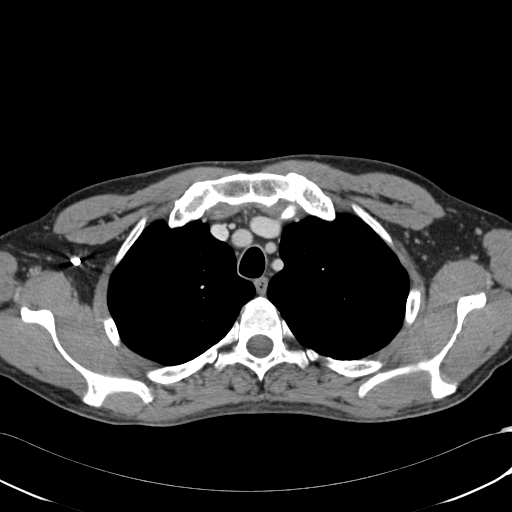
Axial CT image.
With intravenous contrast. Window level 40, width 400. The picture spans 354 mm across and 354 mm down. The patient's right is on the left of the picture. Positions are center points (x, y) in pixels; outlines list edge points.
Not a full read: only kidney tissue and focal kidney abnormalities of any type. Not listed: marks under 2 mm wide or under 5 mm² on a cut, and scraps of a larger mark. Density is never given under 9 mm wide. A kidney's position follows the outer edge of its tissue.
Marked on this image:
No kidney is on this slice, which lies roughly 25 cm above the level of the kidneys.